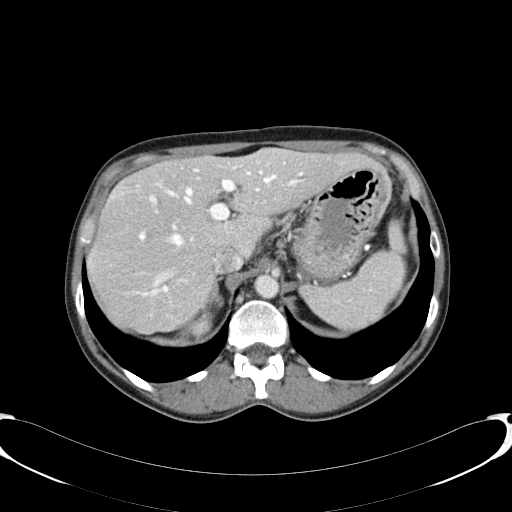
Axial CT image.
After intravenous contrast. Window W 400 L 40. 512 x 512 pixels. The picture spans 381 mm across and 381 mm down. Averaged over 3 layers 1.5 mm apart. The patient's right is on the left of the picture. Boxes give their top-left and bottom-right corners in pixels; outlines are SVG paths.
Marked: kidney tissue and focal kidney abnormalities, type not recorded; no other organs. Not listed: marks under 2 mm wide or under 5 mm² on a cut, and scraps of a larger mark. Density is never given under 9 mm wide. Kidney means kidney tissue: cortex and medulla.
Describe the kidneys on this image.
Right kidney x1=179 y1=314 x2=213 y2=339; the slice crosses its upper pole. No left kidney on this image.
No focal abnormality is marked in the right kidney on this image.